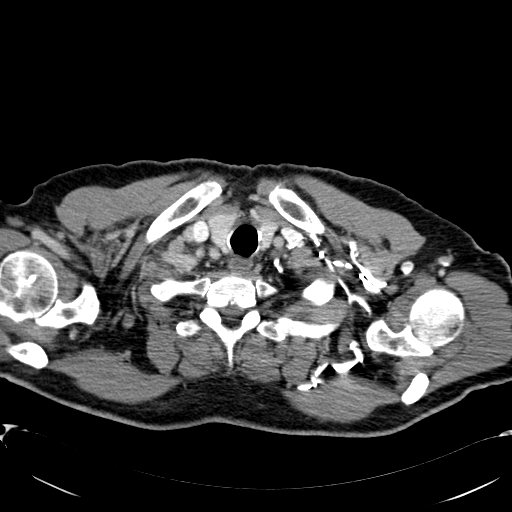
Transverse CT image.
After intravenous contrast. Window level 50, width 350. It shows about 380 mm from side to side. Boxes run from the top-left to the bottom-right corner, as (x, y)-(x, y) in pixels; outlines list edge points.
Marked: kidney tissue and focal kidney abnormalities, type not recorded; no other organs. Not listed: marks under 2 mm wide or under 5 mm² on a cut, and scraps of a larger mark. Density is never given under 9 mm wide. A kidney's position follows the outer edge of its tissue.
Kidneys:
This slice is roughly 28 cm above the level of the kidney and shows no kidney.